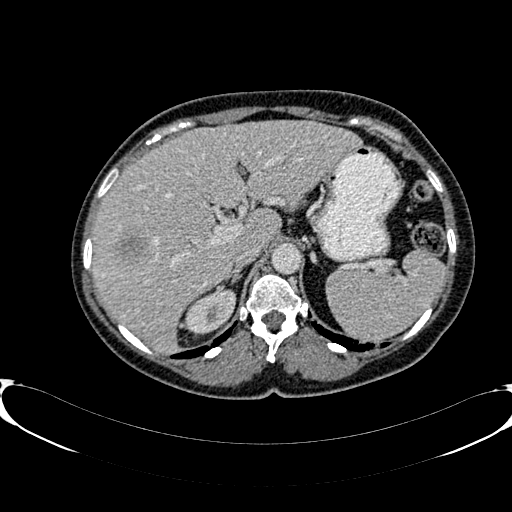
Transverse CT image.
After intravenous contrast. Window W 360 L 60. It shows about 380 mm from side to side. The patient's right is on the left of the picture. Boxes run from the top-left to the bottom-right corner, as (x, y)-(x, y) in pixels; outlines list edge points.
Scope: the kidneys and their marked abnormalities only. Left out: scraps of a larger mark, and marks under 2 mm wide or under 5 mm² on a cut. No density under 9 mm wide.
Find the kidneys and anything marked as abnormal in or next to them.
Right kidney (181, 288)-(236, 336), at the level of its upper pole. The left kidney is not seen on this cut.
The right kidney shows no marked focal abnormality here.